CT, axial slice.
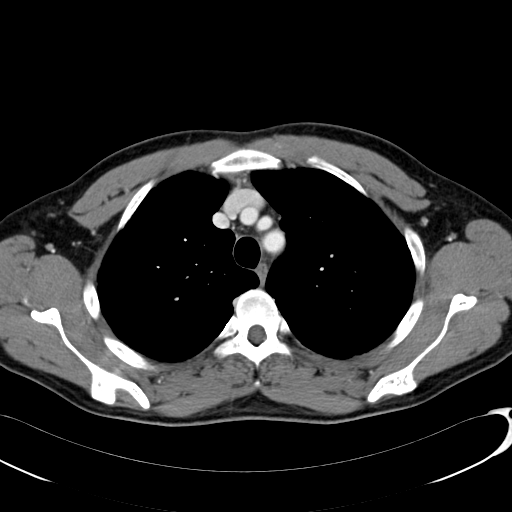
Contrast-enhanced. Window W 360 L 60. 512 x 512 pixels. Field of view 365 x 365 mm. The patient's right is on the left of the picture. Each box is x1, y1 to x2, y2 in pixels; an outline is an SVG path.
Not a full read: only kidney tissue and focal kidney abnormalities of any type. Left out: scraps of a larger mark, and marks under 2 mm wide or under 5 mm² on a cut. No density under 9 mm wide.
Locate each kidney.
The slice lies above the level of the kidneys, by about 22 cm; no kidney tissue is cut.
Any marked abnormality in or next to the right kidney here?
No.
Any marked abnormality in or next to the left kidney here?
No.